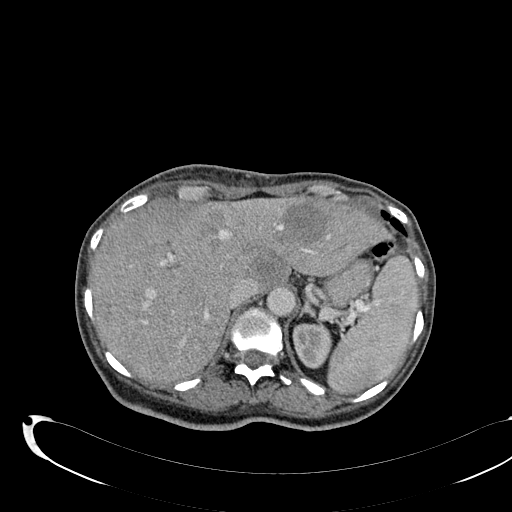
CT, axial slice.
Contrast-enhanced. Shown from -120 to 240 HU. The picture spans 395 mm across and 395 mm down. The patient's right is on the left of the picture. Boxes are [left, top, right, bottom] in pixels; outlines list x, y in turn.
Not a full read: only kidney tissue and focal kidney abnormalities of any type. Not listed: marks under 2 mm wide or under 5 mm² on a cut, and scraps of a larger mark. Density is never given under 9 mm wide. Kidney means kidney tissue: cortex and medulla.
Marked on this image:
No right kidney on this image. Left kidney tissue: [290, 321, 333, 370]; the slice crosses its upper pole.
The left kidney shows no marked lesion here.